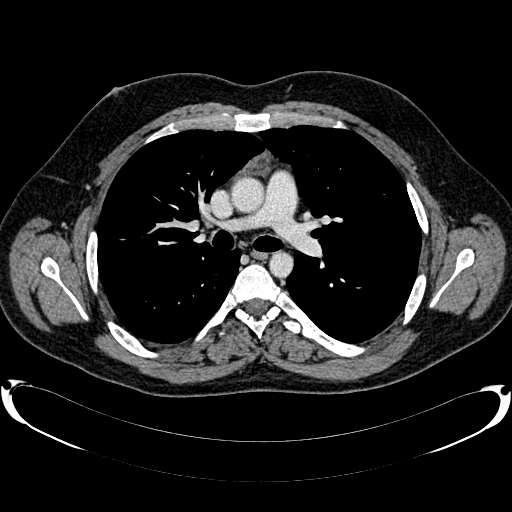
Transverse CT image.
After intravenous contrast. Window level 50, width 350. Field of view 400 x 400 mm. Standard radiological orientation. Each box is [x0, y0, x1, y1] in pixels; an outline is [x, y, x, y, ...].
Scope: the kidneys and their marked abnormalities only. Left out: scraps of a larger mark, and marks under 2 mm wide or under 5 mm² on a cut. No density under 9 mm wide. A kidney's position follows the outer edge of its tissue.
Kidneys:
The slice lies above the level of the kidneys, by roughly 18 cm; no kidney tissue is cut.